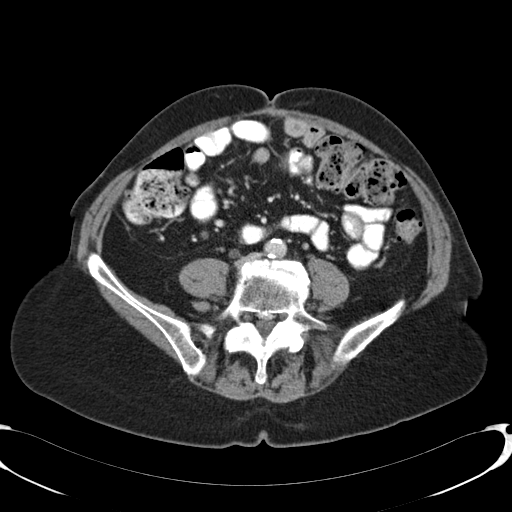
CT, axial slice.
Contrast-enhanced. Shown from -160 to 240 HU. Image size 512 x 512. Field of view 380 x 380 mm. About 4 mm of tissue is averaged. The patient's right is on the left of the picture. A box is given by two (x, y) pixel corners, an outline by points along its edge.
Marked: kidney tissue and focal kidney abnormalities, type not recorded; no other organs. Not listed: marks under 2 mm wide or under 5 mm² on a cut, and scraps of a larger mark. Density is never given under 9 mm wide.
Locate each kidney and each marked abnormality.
No kidney is on this slice, which lies roughly 3 cm below the level of the kidneys.